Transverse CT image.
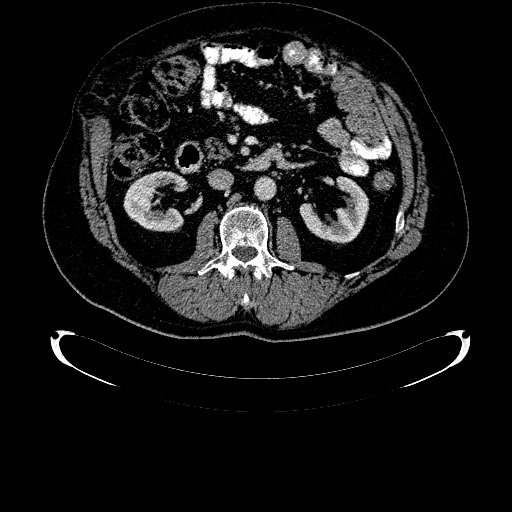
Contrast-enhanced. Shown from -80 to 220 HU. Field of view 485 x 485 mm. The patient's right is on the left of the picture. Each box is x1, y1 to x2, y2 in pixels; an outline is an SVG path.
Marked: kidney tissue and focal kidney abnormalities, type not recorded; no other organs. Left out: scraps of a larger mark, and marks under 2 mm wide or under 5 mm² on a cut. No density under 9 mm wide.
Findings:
Right kidney tissue: x1=122 y1=170 x2=187 y2=234, at the level of its interpolar region. Left kidney tissue: x1=298 y1=175 x2=370 y2=245, at the level of its interpolar region.
No focal abnormality is marked in either kidney on this image.